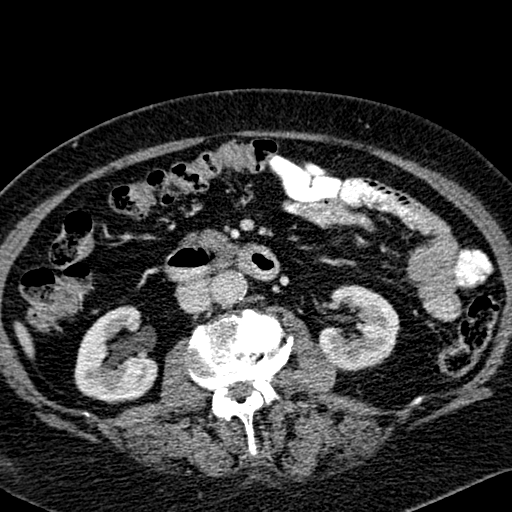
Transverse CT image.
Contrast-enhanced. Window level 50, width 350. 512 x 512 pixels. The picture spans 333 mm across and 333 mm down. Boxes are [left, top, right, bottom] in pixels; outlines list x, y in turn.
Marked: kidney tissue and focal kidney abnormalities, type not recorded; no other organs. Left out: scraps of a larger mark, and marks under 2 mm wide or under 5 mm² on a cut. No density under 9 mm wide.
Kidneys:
Right kidney [73, 306, 159, 403], at the level of its mid portion. The left renal parenchyma is at [318, 284, 401, 373]; the slice crosses its mid portion.
No abnormality is recorded in either kidney on this cut.